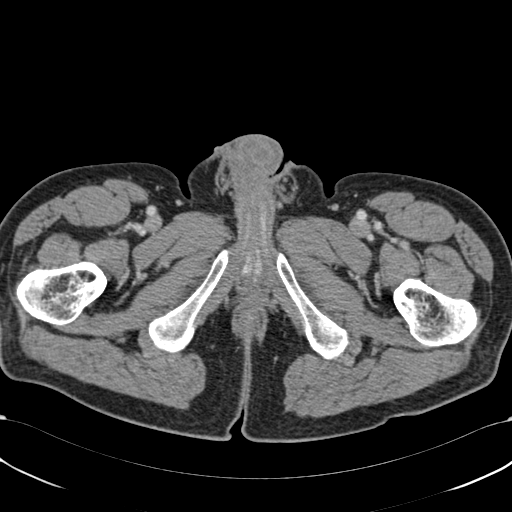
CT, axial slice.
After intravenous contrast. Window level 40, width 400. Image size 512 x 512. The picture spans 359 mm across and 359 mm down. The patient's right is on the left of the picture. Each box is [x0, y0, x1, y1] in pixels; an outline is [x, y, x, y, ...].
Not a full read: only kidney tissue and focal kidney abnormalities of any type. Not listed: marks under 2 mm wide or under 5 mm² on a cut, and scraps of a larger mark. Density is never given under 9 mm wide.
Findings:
No kidney is on this slice, which lies about 21 cm below the level of the kidneys.